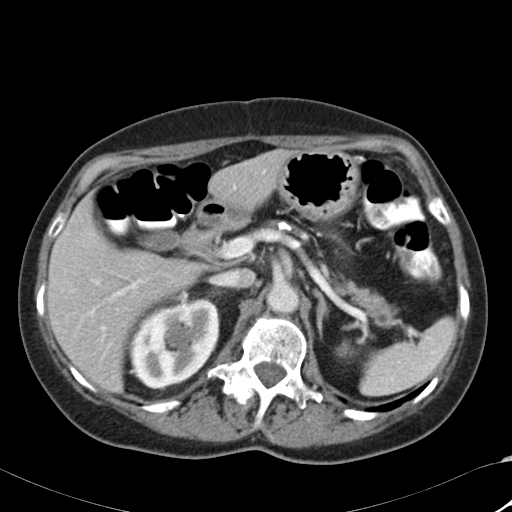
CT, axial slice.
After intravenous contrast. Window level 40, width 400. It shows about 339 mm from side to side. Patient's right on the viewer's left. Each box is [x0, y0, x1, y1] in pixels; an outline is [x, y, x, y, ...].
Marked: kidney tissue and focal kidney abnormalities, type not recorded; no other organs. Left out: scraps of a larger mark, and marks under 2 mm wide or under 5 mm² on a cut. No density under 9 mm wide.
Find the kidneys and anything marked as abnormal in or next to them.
Right kidney tissue: outline [193, 301, 209, 301, 213, 305, 215, 304, 217, 310, 217, 342, 209, 357, 203, 366, 195, 374, 181, 382, 173, 383, 163, 388, 155, 388, 145, 384, 137, 375, 135, 366, 132, 361, 132, 348, 134, 338, 140, 331, 142, 324, 149, 319, 156, 311, 174, 308]; the slice crosses its upper third. There is no left kidney.
No lesion is recorded in the right kidney on this cut.